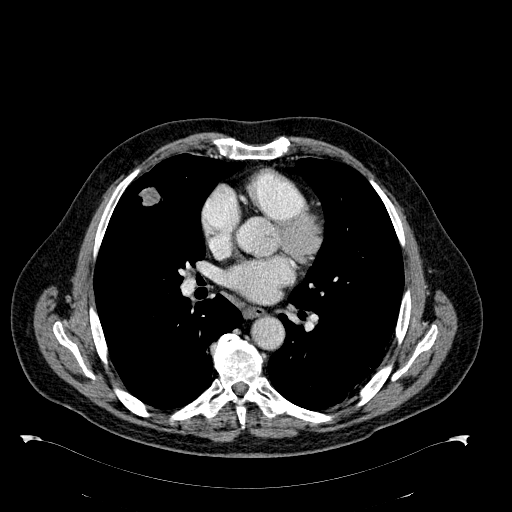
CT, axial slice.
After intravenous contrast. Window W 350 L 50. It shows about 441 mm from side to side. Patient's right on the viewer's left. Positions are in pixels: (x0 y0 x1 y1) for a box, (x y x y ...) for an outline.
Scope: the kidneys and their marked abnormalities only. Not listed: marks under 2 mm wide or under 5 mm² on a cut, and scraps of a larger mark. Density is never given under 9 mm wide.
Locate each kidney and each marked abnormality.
No kidney is on this slice, which lies roughly 10 cm above the level of the kidneys.